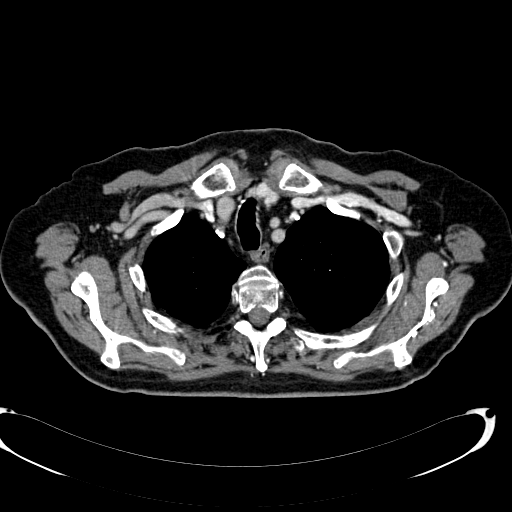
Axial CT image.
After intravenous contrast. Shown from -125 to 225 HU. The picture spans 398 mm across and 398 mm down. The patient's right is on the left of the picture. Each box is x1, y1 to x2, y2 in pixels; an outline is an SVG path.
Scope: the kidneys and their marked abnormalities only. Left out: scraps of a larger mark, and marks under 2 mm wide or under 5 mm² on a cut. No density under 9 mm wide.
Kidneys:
No kidney is on this slice, which lies roughly 22 cm above the level of the kidneys.